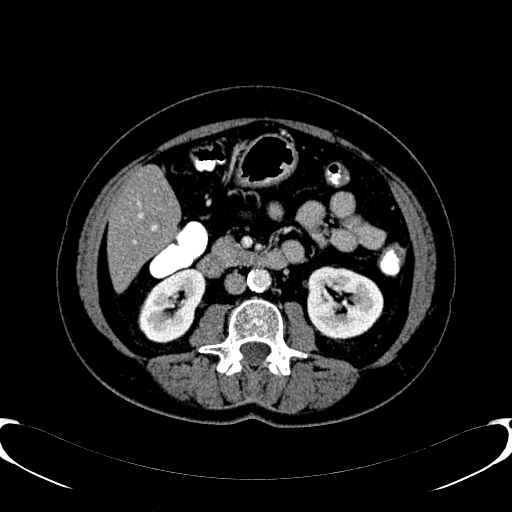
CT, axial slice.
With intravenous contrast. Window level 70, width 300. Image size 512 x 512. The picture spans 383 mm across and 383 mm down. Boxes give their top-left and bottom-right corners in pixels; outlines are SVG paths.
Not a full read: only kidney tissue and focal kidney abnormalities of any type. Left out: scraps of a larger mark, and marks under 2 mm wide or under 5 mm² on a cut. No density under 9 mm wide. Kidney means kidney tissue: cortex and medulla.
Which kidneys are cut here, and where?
Right kidney tissue: outline M191 269L203 274L205 279V290L199 303L195 308L194 320L190 328L180 338L166 343H160L149 339L139 326V317L144 301L158 283L163 281L172 274Z. Left kidney tissue: outline M325 267L345 269L357 273L372 281L380 291L382 298L384 299V307L382 308L381 314L372 326L361 335L348 339L333 338L318 330L312 322L308 312L310 277L314 271Z.
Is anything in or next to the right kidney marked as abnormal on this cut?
No. No abnormality is recorded in the right kidney on this cut.
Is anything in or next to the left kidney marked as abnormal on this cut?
No. The left kidney shows no marked abnormality here.